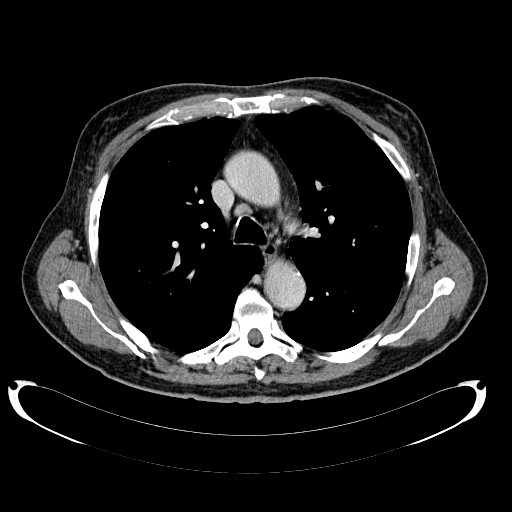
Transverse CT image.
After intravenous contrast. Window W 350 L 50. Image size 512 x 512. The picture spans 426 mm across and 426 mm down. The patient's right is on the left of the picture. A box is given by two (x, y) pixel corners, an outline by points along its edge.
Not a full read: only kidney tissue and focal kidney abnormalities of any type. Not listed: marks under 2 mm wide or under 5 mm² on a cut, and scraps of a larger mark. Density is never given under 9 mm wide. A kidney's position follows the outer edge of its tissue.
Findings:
This slice is roughly 17 cm above the level of the kidneys and shows no kidney.